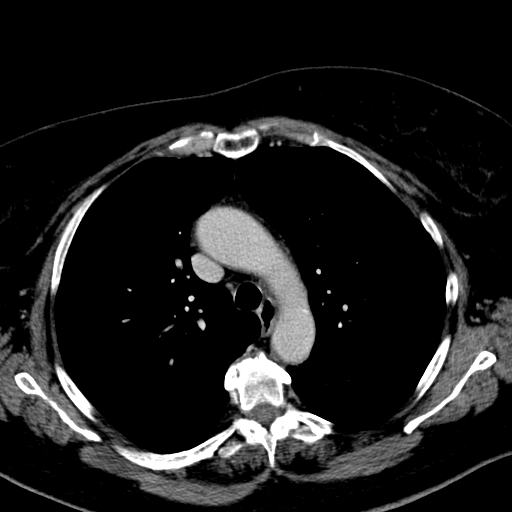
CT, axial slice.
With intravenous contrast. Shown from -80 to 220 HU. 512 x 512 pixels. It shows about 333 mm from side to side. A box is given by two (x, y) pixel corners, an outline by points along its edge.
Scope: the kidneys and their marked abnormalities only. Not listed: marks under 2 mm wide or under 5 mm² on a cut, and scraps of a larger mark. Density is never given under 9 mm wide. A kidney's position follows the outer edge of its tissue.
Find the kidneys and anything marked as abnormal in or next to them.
This slice is roughly 17 cm above the level of the kidneys and shows no kidney.